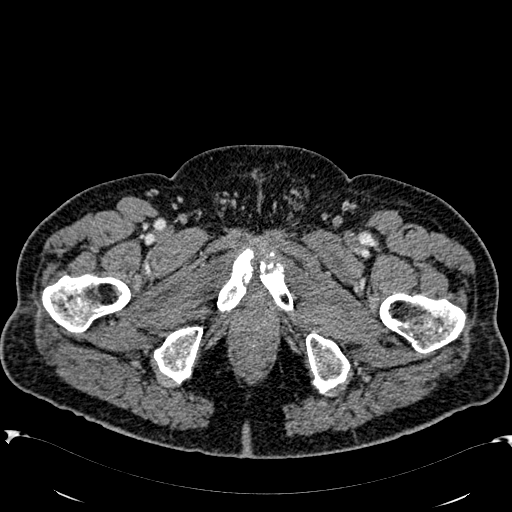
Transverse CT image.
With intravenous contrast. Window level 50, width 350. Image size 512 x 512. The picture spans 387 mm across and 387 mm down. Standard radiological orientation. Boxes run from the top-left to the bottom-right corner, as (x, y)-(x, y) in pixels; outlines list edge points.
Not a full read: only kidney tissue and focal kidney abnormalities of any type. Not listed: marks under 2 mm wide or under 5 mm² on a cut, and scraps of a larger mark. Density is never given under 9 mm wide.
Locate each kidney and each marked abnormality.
The slice lies below the level of the kidneys, by about 22 cm; no kidney tissue is cut.